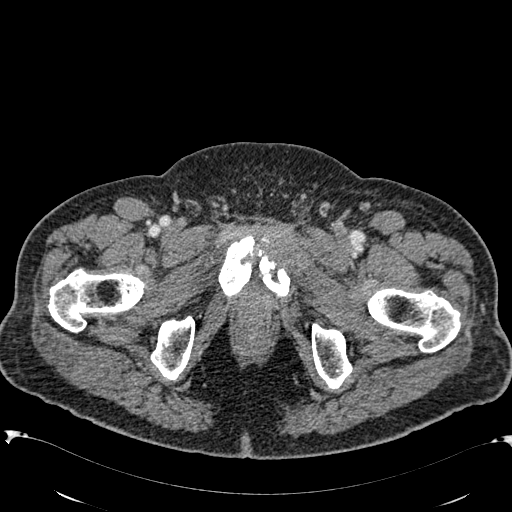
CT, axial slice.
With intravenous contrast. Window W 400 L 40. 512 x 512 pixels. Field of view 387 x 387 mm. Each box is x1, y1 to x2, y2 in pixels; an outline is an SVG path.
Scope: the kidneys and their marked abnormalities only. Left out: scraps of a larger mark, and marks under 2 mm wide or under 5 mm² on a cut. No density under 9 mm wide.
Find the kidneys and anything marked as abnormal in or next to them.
This slice is about 21 cm below the level of the kidneys and shows no kidney.